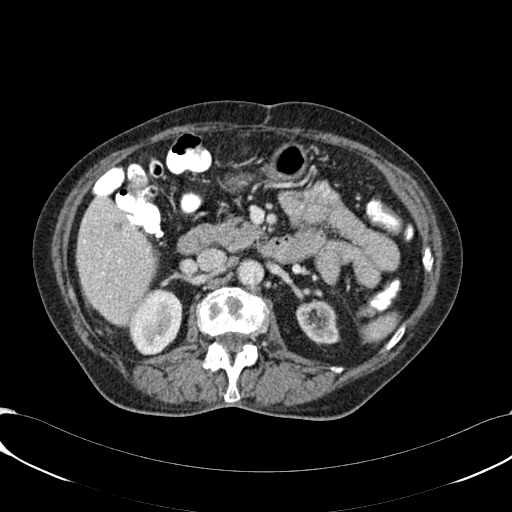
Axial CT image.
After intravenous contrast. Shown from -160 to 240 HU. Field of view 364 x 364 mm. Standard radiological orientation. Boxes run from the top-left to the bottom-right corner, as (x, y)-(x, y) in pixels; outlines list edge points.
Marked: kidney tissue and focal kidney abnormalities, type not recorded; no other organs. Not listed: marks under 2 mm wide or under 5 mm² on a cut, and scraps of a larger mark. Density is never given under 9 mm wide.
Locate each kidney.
Right kidney tissue: (130, 289)-(184, 357); the slice crosses its upper pole. The left renal parenchyma is at (294, 300)-(341, 345).
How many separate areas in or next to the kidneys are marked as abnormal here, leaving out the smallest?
None.
No focal abnormality is marked in either kidney on this image.